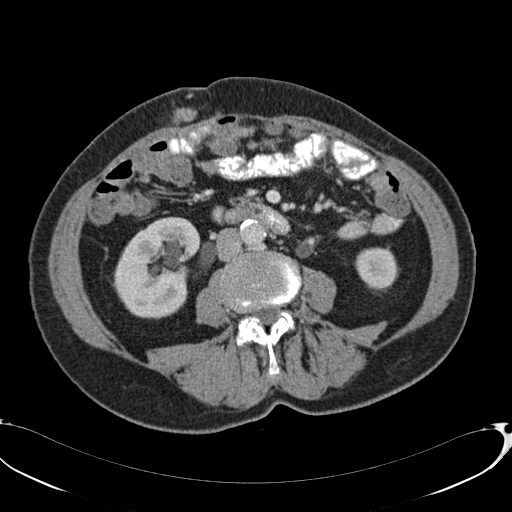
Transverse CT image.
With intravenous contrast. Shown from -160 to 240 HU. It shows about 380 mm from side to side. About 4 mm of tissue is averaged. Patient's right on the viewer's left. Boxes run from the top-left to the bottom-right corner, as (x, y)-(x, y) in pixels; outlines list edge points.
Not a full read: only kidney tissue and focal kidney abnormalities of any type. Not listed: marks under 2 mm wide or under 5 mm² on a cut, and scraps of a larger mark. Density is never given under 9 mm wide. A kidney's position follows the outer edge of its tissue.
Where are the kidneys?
The right renal parenchyma is at (114, 216)-(202, 320). Left kidney tissue: (355, 247)-(401, 290); the slice crosses its lower pole.
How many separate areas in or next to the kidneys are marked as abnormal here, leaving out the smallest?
None.
No focal abnormality is marked in either kidney on this image.